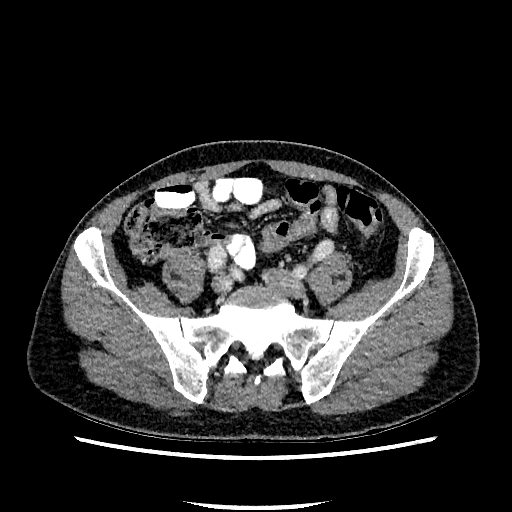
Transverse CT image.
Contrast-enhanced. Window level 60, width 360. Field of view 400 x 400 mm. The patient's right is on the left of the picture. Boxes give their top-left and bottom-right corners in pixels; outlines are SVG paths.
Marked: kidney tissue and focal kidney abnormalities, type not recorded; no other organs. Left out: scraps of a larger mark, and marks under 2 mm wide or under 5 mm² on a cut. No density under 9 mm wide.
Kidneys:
The slice lies below the level of the kidneys, by about 9 cm; no kidney tissue is cut.